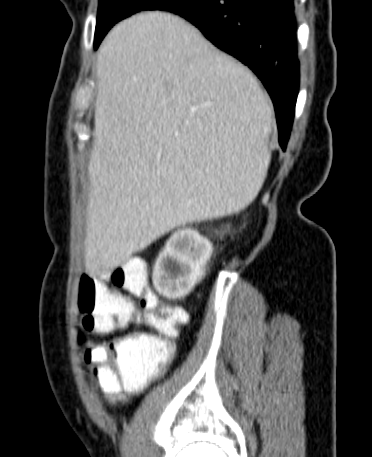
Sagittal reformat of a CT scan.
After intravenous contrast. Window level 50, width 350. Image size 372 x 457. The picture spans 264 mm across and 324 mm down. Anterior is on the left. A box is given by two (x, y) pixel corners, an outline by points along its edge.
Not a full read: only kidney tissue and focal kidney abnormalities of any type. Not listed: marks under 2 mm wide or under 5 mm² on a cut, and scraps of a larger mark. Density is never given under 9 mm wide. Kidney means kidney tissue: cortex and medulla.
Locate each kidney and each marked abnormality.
Right kidney tissue: outline (186, 227) (193, 227) (197, 229) (205, 237) (209, 239) (211, 245) (209, 247) (210, 258) (207, 261) (202, 275) (197, 281) (198, 285) (195, 286) (192, 290) (181, 298) (169, 298) (160, 294) (154, 285) (153, 273) (157, 263) (156, 260) (163, 246) (168, 242) (168, 240) (180, 229).
No focal abnormality is recorded in the right kidney on this cut.